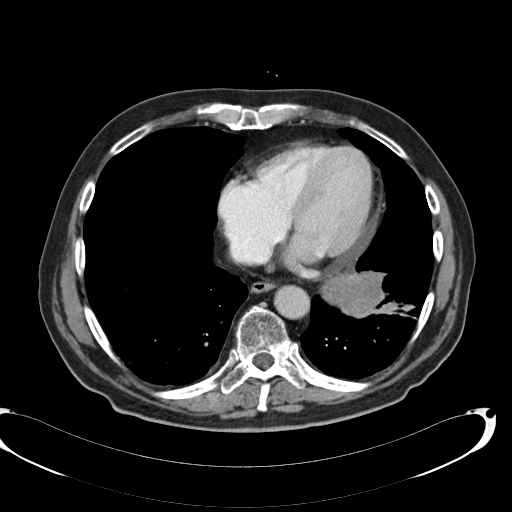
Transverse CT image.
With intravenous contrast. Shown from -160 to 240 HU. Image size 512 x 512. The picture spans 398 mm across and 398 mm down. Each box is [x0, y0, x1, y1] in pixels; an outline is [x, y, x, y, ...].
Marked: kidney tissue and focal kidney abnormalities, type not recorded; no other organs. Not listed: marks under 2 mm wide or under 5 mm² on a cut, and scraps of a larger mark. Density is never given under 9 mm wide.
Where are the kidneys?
No kidney is on this slice, which lies roughly 8 cm above the level of the kidneys.
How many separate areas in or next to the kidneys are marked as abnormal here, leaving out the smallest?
None.